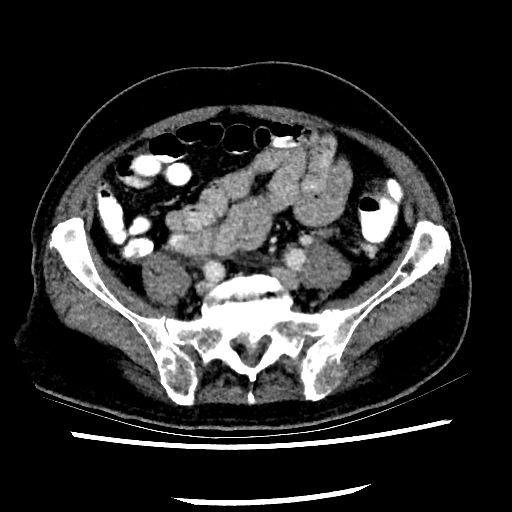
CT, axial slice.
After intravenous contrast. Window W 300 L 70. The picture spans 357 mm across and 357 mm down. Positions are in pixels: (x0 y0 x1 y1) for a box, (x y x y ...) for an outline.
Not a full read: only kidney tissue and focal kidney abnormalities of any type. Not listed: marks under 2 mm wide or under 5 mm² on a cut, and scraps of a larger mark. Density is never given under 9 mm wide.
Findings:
No kidney is on this slice, which lies less than 3 cm below the level of the kidneys.